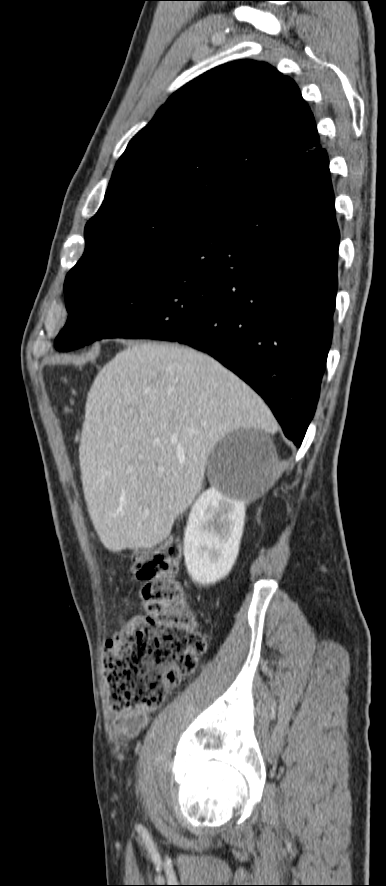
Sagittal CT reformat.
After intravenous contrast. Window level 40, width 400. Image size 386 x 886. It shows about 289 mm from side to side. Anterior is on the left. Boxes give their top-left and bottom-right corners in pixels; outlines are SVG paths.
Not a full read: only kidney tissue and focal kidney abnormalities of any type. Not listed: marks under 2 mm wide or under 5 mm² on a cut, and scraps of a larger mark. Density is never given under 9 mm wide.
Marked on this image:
Right kidney tissue: outline M209 485H217L224 493L234 499H246L248 506L245 509L243 535L241 537L239 551L237 553V558L231 571L220 580H217L214 584H198L188 572L187 563L185 561L184 556V537L185 530L187 528L188 517L191 512L193 504L204 491L208 490Z.
58 by 52 mm focal lesion of the right kidney, posterior upper pole, outline M240 427H256L258 429L268 431L270 433L272 442L275 447L278 459L276 473L271 485L261 497H259L251 503H247L244 499H232L228 497L222 493L215 485H211L204 473L208 455L213 450V447L220 439H222L228 433L235 431Z; mean about 35 HU, lower than the kidney tissue beside it (about 130 HU).